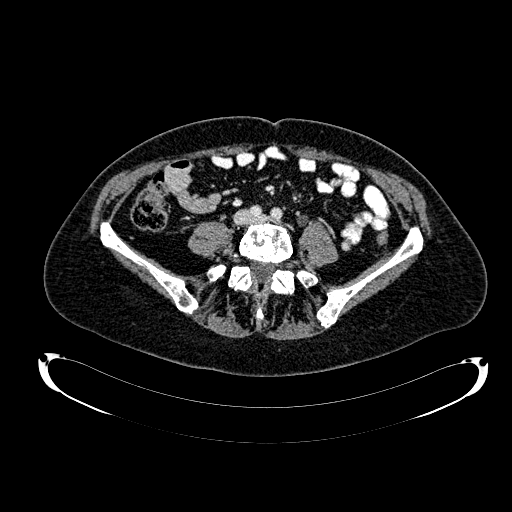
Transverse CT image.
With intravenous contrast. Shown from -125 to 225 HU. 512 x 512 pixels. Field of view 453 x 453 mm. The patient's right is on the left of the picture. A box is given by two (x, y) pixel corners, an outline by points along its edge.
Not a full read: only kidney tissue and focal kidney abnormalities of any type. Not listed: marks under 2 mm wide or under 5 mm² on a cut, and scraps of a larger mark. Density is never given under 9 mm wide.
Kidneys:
No kidney is on this slice, which lies less than 3 cm below the level of the kidneys.